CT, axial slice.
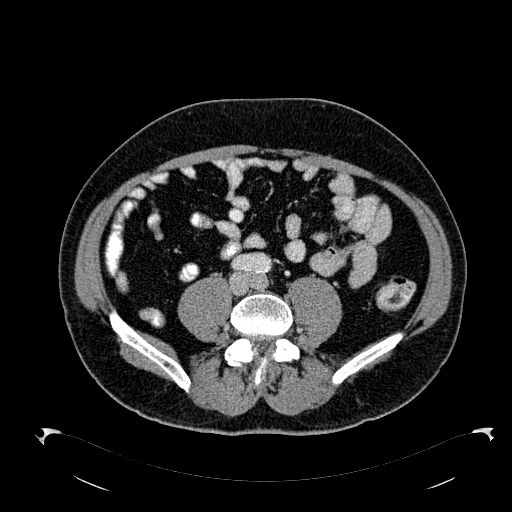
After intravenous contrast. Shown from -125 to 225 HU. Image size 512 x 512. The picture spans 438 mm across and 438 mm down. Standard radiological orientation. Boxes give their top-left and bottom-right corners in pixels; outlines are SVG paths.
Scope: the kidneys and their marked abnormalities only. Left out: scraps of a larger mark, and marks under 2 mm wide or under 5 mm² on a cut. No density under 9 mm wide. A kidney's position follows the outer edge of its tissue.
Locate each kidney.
No kidney is on this slice, which lies less than 3 cm below the level of the kidneys.
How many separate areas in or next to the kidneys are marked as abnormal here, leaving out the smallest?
None.